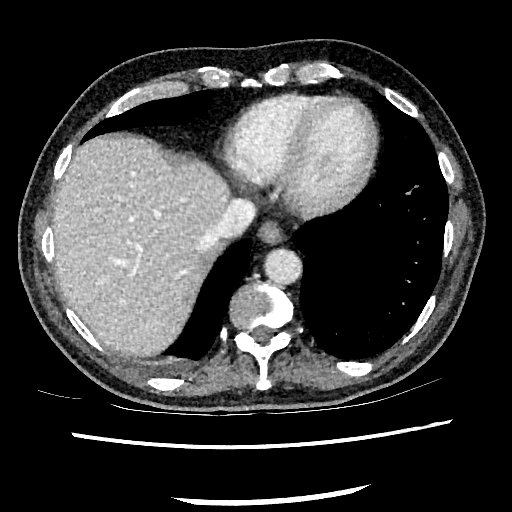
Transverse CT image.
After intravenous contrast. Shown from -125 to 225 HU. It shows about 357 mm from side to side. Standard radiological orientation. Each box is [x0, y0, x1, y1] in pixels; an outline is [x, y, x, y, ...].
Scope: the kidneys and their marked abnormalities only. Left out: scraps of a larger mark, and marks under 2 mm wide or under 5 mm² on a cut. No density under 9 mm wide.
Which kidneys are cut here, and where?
No kidney is on this slice, which lies about 5 cm above the level of the kidneys.
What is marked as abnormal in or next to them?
None.